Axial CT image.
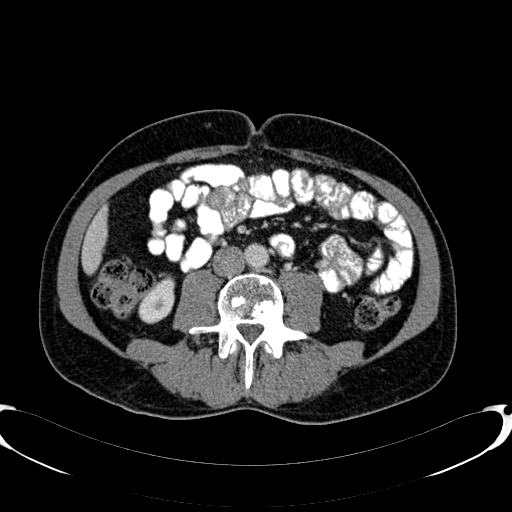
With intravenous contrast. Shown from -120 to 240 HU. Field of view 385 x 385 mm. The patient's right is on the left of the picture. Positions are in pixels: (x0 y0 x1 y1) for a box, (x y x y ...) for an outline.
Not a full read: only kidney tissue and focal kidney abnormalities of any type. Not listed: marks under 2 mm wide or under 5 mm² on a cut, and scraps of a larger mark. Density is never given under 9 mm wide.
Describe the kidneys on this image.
The right renal parenchyma is at (138 279 176 325); the slice crosses its lower third. The left kidney ends at about this level.
No focal abnormality is marked in the right kidney on this image.